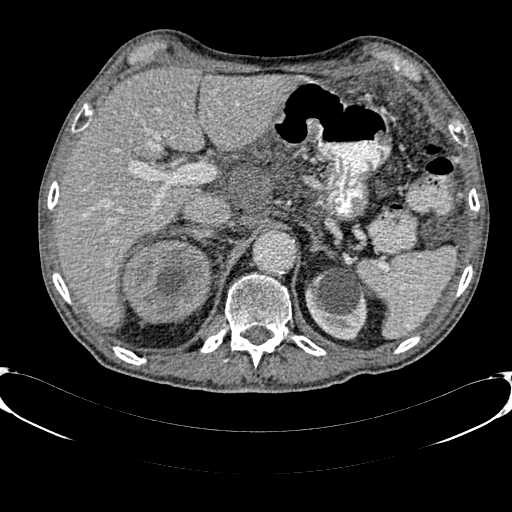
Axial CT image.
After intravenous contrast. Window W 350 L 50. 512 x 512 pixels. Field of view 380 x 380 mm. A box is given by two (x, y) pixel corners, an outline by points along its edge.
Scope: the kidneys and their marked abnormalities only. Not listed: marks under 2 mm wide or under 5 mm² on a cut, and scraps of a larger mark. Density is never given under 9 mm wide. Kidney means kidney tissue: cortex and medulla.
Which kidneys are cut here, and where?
The right renal parenchyma is at (120, 240)-(212, 324). Left kidney tissue: outline (326, 270) (326, 274) (319, 281) (317, 286) (317, 295) (321, 305) (329, 312) (340, 316) (348, 315) (357, 306) (361, 298) (361, 291) (363, 290) (364, 292) (366, 304) (366, 318) (358, 334) (352, 339) (342, 339) (331, 336) (325, 332) (309, 314) (305, 299) (306, 289) (315, 276), cut through its upper third.
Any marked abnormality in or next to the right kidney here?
No. The right kidney shows no marked abnormality here.
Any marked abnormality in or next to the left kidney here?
Yes. Abnormality of the left kidney, anterior part, 37 x 33 mm, at (316, 267)-(362, 317); average density 10 HU, near water density.